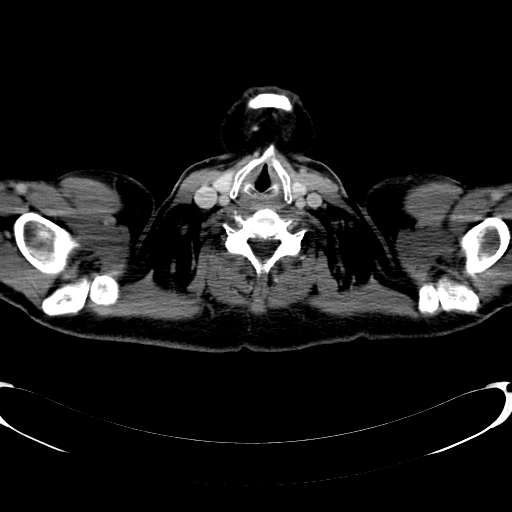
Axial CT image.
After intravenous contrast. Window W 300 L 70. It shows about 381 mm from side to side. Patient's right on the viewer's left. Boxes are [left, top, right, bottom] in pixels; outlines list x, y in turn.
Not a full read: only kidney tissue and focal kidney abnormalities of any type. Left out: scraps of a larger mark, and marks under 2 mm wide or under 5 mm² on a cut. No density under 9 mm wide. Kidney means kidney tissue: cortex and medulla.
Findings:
This slice is roughly 27 cm above the level of the kidneys and shows no kidney.